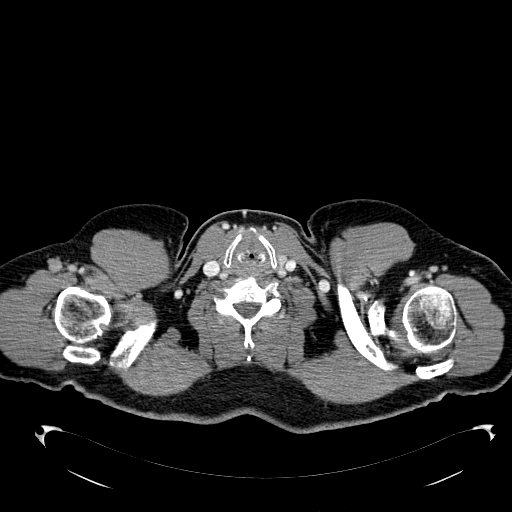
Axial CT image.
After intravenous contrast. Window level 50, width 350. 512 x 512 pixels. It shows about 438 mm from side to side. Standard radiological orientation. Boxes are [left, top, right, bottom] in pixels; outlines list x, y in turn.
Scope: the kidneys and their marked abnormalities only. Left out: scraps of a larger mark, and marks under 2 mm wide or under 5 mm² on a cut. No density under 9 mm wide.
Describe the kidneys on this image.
No kidney is on this slice, which lies roughly 30 cm above the level of the kidneys.